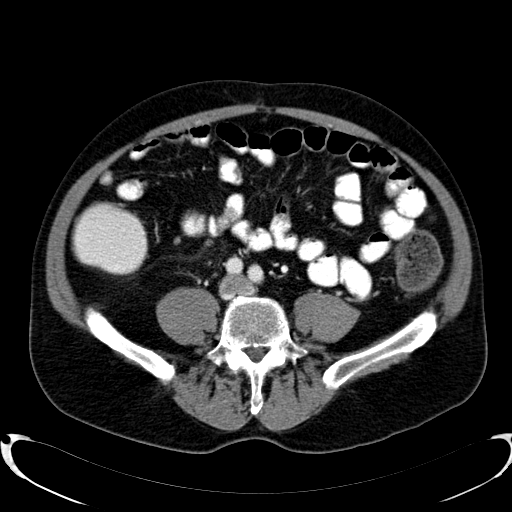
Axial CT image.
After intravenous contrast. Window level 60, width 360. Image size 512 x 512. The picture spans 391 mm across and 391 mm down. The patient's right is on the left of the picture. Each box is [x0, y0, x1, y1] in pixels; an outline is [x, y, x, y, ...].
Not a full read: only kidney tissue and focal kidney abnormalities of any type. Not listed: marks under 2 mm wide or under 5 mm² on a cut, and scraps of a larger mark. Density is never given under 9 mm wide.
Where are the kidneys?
The slice lies below the level of the kidney, by less than 3 cm; no kidney tissue is cut.
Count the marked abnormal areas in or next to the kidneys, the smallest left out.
None.